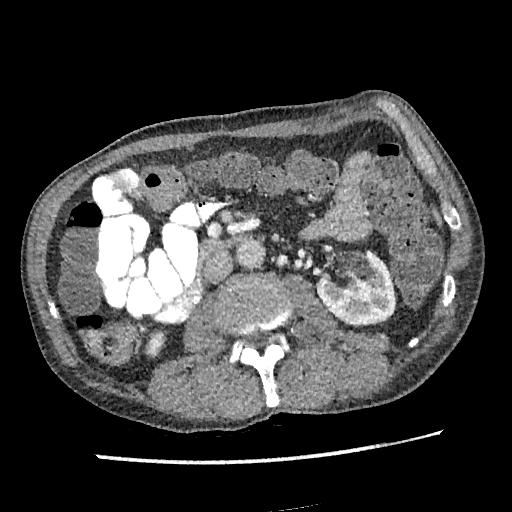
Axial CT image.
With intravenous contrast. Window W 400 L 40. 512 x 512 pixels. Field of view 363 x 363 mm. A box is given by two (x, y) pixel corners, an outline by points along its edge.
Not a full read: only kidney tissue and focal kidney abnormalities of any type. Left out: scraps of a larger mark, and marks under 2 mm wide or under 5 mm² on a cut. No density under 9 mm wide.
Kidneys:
Right kidney tissue: outline (162, 329) (164, 330) (166, 334) (165, 346) (162, 348) (161, 353) (157, 357) (152, 358) (147, 353) (147, 344) (148, 341) (151, 338) (151, 334) (154, 333) (155, 331); the slice crosses its lower third. Left kidney tissue: outline (368, 252) (379, 258) (389, 273) (392, 281) (393, 294) (395, 294) (395, 310) (392, 314) (381, 322) (358, 325) (344, 321) (332, 313) (322, 302) (318, 294) (318, 286) (324, 278) (327, 278) (333, 284) (344, 288) (347, 287) (353, 279) (367, 281) (373, 275) (368, 260) (366, 258) (366, 254), cut through its middle third.
No focal abnormality is marked in either kidney on this image.